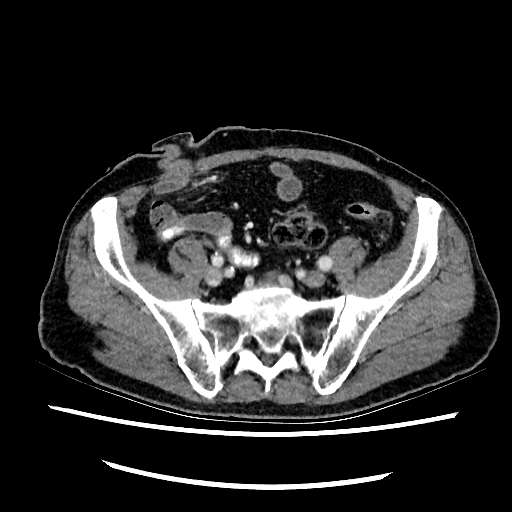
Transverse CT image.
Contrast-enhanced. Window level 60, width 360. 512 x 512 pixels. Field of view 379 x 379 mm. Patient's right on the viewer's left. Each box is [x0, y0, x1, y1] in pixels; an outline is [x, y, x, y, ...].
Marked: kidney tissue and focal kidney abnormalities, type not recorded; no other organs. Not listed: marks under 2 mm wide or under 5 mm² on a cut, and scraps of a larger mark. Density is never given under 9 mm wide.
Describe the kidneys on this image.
The slice lies below the level of the kidneys, by about 9 cm; no kidney tissue is cut.